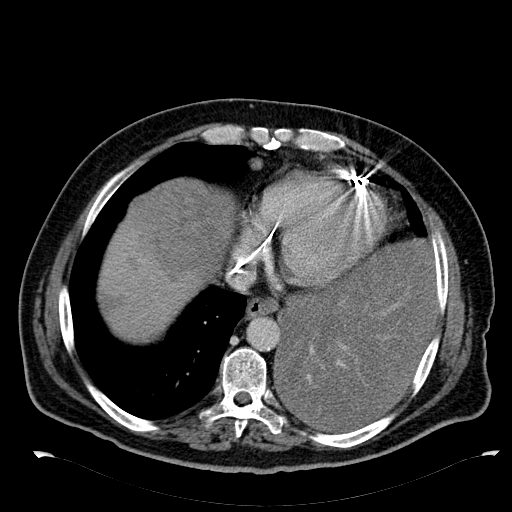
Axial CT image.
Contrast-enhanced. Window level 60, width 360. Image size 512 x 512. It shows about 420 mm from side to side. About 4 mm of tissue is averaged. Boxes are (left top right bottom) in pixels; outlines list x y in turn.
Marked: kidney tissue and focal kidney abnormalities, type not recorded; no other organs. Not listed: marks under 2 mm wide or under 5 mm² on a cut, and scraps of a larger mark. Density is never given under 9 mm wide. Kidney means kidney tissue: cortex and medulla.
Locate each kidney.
This slice is roughly 10 cm above the level of the kidneys and shows no kidney.
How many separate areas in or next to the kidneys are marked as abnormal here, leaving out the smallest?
None.